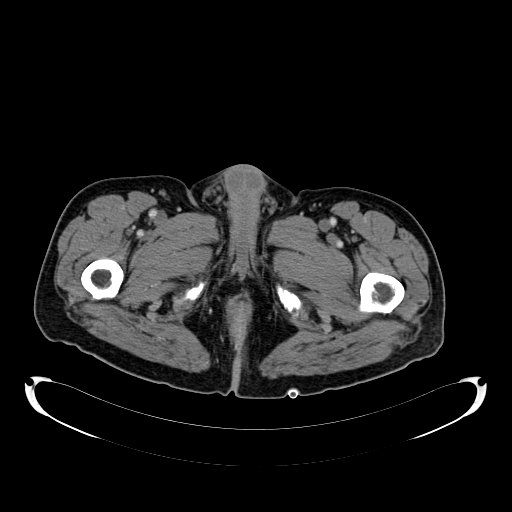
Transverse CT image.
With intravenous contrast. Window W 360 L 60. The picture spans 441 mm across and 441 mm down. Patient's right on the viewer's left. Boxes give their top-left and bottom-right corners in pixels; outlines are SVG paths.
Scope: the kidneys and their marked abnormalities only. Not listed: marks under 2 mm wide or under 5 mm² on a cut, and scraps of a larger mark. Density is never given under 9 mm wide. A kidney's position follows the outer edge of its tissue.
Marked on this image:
The slice lies below the level of the kidneys, by roughly 19 cm; no kidney tissue is cut.